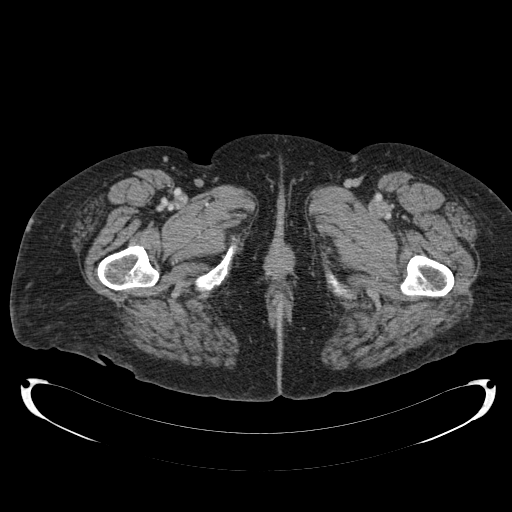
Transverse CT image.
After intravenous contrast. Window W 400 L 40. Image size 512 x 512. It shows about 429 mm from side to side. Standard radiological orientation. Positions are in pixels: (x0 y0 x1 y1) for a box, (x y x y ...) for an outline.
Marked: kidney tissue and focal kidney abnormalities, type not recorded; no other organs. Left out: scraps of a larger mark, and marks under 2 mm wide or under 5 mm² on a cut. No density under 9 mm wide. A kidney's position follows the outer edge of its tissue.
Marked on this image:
The slice lies below the level of the kidney, by about 23 cm; no kidney tissue is cut.